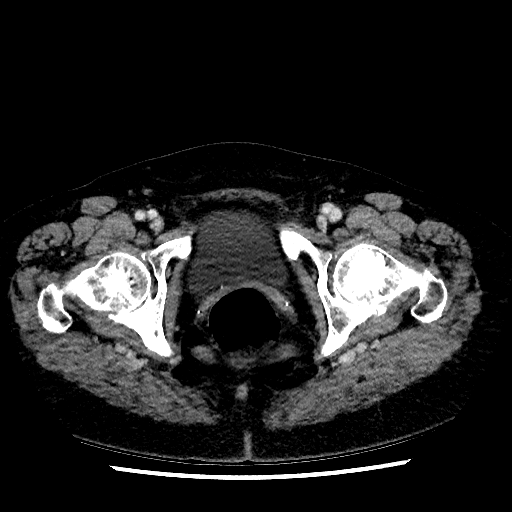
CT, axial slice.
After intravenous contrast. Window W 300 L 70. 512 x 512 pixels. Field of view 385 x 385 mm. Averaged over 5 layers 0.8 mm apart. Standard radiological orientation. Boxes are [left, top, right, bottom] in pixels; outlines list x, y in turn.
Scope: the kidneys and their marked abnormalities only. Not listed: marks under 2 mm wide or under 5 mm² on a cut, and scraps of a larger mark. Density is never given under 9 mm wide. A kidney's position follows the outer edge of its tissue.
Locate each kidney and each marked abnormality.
This slice is roughly 19 cm below the level of the kidneys and shows no kidney.